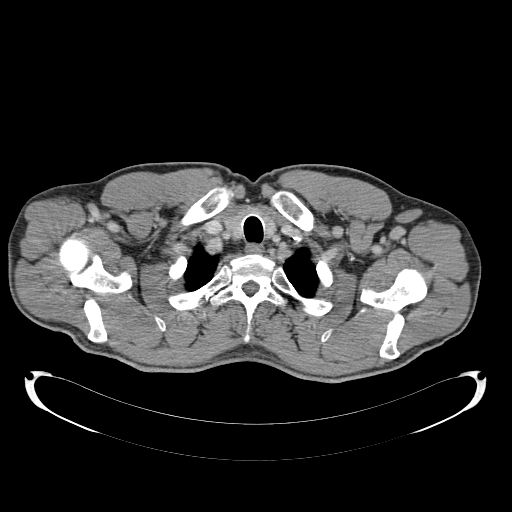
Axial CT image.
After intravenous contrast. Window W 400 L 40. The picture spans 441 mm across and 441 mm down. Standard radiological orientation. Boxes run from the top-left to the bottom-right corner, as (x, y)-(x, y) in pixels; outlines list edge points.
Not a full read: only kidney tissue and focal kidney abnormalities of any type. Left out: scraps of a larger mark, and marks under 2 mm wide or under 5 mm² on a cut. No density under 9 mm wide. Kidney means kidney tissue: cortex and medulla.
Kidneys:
No kidney is on this slice, which lies about 28 cm above the level of the kidneys.